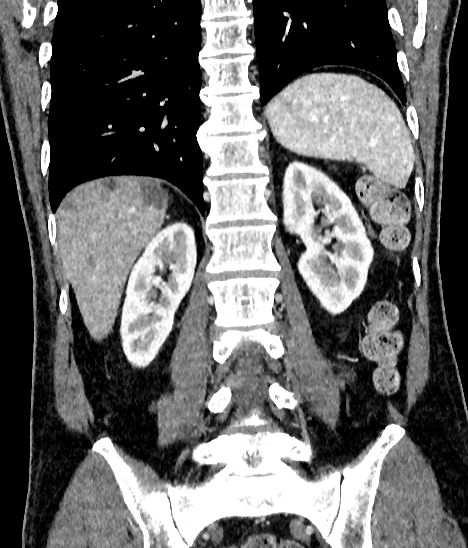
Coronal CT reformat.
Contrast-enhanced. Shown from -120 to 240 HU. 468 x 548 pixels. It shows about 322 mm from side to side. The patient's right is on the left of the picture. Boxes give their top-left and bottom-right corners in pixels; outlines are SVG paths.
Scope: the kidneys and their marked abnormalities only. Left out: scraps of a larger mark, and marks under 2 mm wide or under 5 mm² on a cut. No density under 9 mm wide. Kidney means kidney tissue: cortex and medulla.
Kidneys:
Right kidney tissue: x1=119 y1=219 x2=199 y2=369. Left kidney tissue: x1=281 y1=159 x2=376 y2=315.
No focal abnormality is recorded in either kidney on this cut.